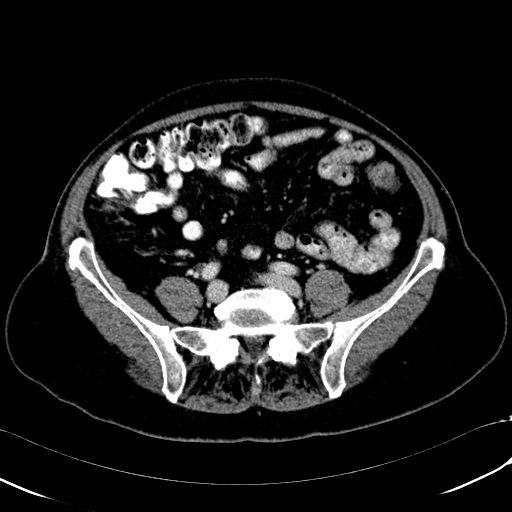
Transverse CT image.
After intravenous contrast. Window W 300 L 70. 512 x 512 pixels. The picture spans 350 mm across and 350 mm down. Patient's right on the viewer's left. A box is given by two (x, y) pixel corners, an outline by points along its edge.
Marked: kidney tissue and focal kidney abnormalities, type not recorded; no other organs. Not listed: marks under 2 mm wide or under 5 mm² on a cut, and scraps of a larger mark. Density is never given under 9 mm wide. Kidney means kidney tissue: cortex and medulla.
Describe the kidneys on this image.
The slice lies below the level of the kidneys, by roughly 4 cm; no kidney tissue is cut.